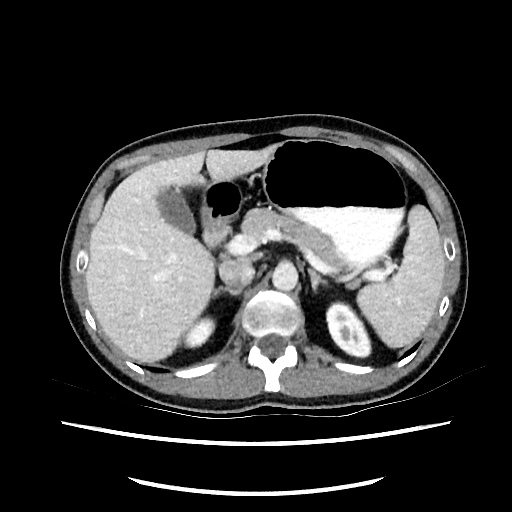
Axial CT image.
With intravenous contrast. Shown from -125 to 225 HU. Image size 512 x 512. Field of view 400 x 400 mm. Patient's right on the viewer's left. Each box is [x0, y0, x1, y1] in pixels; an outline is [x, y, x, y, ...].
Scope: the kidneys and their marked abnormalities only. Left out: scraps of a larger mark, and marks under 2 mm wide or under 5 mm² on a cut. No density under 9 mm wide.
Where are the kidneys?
Right kidney tissue: outline [202, 320, 213, 320, 214, 324, 213, 330, 207, 340, 200, 346, 184, 345, 185, 338, 190, 329, 195, 324], cut through its upper pole. Left kidney tissue: outline [337, 302, 343, 302, 350, 305, 355, 315, 362, 323, 370, 343, 370, 355, 363, 358, 354, 357, 343, 351, 334, 340, 328, 327, 326, 314, 328, 309], at the level of its upper pole.
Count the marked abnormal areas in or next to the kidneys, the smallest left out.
None.
No focal abnormality is marked in either kidney on this image.